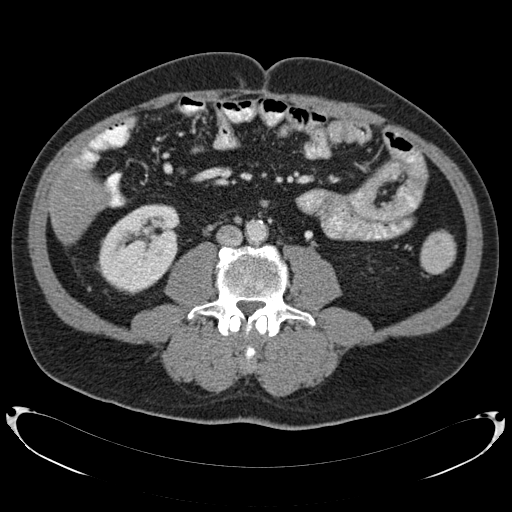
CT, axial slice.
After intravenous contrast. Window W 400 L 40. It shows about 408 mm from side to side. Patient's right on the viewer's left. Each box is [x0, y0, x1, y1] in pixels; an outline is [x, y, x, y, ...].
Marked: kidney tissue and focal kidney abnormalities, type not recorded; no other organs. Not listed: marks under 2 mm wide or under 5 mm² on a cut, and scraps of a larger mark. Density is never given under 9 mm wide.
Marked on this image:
Right kidney tissue: outline [151, 205, 172, 207, 177, 213, 178, 225, 173, 229, 174, 232, 176, 233, 176, 255, 174, 256, 171, 265, 169, 266, 166, 272, 153, 285, 148, 287, 147, 289, 137, 292, 120, 289, 108, 280, 106, 274, 104, 275, 101, 272, 100, 251, 102, 250, 104, 238, 107, 236, 112, 227, 116, 225, 122, 218, 127, 216, 129, 213, 143, 206], at the level of its middle third. This cut lies at the very end of the left kidney.
The right kidney shows no marked focal abnormality here.